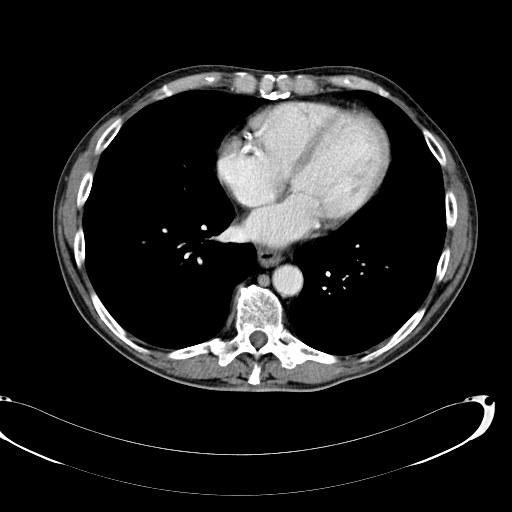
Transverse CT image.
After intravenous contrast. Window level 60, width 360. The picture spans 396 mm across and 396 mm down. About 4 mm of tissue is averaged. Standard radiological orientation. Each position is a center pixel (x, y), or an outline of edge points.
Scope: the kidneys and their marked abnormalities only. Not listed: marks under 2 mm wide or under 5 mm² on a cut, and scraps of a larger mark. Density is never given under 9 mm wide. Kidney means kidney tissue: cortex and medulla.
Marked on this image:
No kidney is on this slice, which lies about 8 cm above the level of the kidney.